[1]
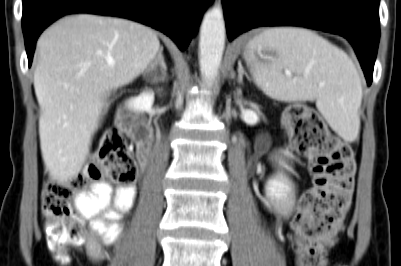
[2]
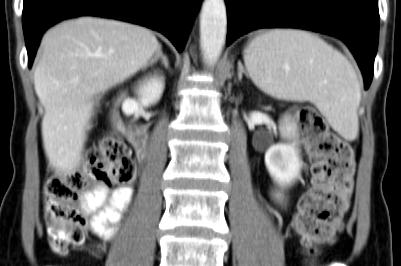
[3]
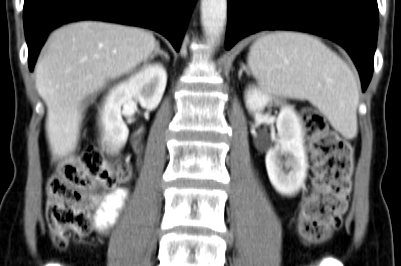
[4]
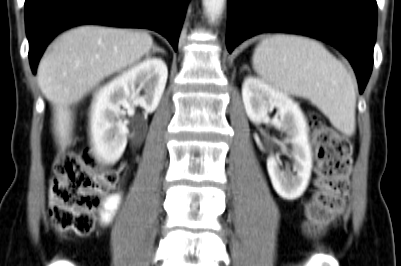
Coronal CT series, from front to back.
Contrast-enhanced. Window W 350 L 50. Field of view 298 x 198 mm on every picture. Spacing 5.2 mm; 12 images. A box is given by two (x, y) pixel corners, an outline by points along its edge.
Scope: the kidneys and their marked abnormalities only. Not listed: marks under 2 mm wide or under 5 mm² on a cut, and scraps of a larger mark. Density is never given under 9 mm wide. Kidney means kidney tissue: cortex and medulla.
Left kidney: first seen on image 1. Right kidney: first seen on image 2. Image 2: right kidney (136, 75)-(166, 105) and left kidney (263, 117)-(303, 188). No focal lesion is marked on images 1 to 4.
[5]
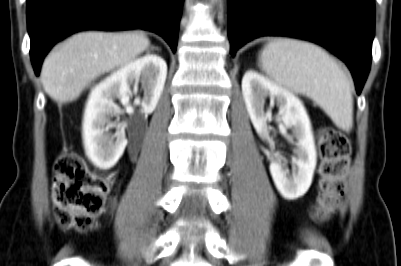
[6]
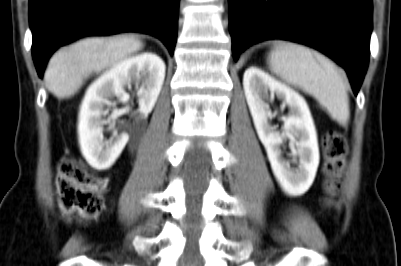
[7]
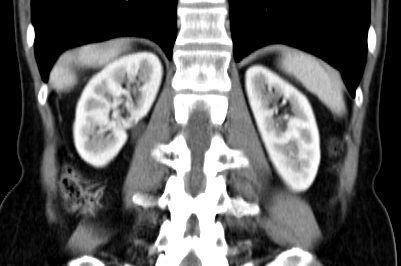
On image 6, right kidney (76, 49)-(167, 173) and left kidney (241, 64)-(322, 198). No focal lesion is marked on images 5 to 7.
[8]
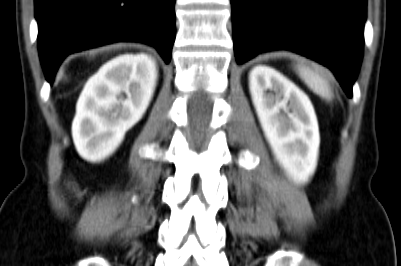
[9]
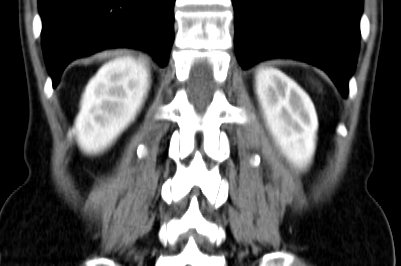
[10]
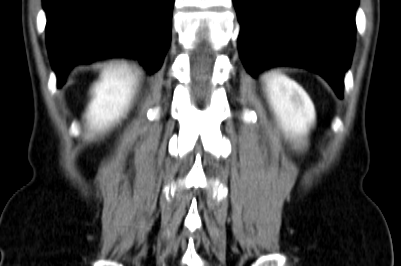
Image 8: right kidney (69, 51)-(160, 164) and left kidney (248, 62)-(322, 187). No focal lesion is marked on images 8 to 10. Right kidney: last seen on image 10.
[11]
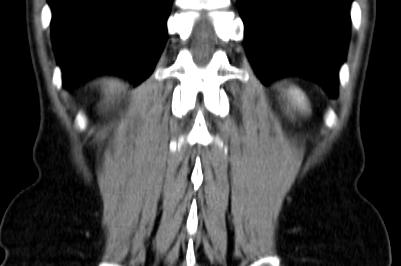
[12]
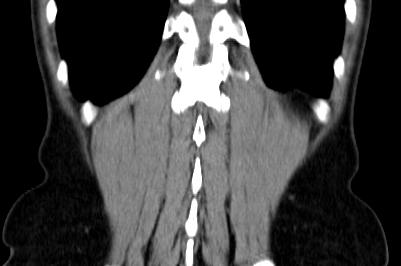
On image 11, left kidney (286, 85)-(310, 113). Images 11 to 12: no focal lesion recorded. Left kidney: last seen on image 11.
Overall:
The right kidney measures about 9.5 cm from pole to pole (tissue volume about 110 mL), with no marked focal lesions.
Left kidney: about 10.5 cm long, about 100 mL of kidney tissue, no marked focal lesions.